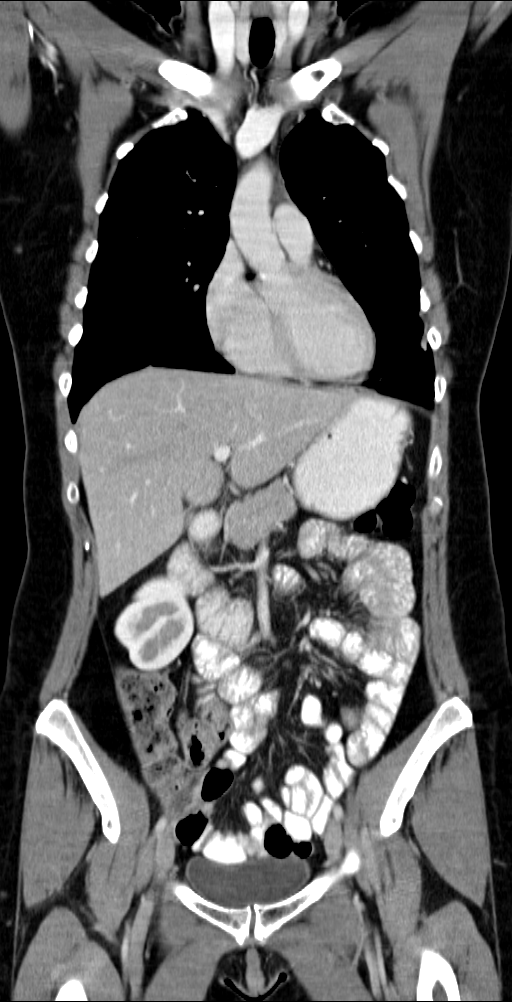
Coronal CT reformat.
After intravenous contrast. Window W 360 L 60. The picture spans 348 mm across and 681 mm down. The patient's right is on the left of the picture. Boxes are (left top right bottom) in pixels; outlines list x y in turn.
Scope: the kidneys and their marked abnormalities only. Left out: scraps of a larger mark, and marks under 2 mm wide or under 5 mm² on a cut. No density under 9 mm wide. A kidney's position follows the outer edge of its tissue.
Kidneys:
Right kidney tissue: outline (160 576 170 576 175 578 179 580 185 587 187 592 187 599 190 605 194 621 193 632 181 653 170 664 157 671 142 671 132 663 131 657 116 635 115 628 117 621 124 609 135 599 136 594 140 588 150 579). No left kidney on this image.
No focal abnormality is marked in the right kidney on this image.